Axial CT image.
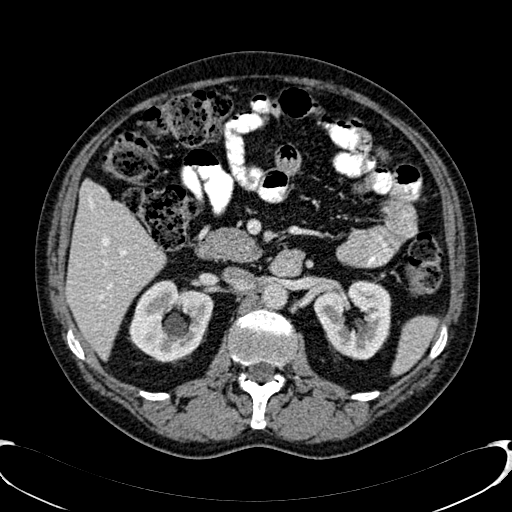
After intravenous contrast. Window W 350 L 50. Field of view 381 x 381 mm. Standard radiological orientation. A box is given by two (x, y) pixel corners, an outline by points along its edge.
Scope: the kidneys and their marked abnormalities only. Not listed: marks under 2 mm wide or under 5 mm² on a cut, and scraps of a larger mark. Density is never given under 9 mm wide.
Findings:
The right renal parenchyma is at (128, 279)-(216, 363). Left kidney tissue: (312, 279)-(393, 361).
No focal abnormality is marked in either kidney on this image.